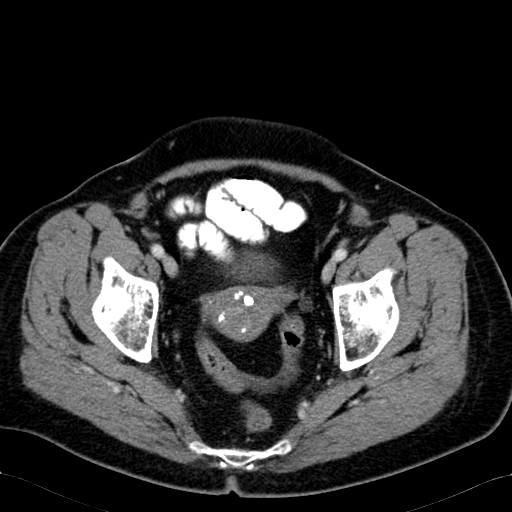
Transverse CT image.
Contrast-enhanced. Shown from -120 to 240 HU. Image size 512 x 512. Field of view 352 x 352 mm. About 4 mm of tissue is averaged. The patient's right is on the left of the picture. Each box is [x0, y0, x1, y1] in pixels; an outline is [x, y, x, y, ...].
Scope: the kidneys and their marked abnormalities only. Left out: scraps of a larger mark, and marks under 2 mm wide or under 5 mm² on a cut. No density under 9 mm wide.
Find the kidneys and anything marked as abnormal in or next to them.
The slice lies below the level of the kidney, by about 13 cm; no kidney tissue is cut.